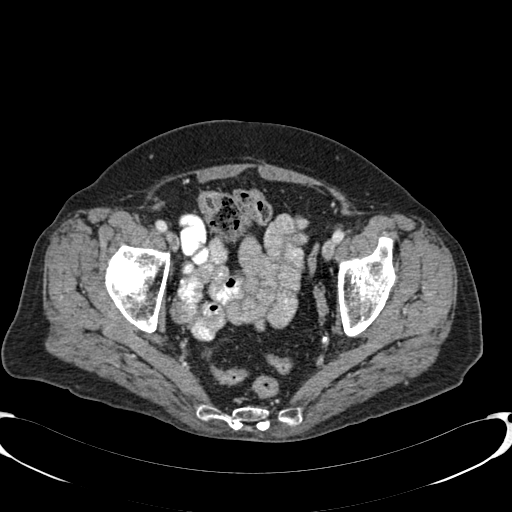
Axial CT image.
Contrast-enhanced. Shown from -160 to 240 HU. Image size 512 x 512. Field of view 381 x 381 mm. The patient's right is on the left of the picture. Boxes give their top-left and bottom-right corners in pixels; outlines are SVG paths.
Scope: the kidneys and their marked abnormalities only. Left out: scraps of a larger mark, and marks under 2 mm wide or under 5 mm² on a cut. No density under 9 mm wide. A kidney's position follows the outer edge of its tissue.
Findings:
No kidney is on this slice, which lies roughly 10 cm below the level of the kidney.